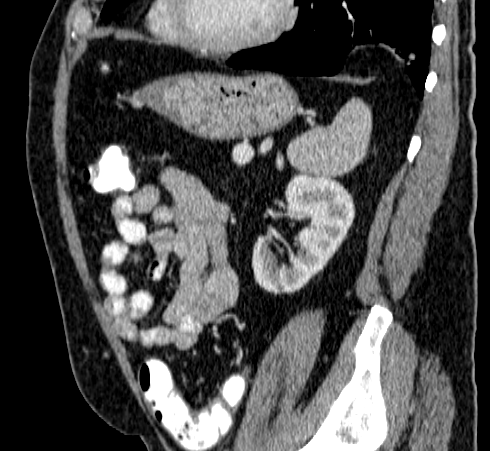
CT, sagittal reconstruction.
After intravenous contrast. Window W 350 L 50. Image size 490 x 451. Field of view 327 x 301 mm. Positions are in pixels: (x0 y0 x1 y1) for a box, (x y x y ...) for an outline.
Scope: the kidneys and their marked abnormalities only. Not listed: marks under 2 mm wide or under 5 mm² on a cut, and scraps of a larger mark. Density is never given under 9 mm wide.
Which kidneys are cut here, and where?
The left renal parenchyma is at (250 173 356 296).
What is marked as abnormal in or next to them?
- Left renal abnormality, at (277 286 284 293); under 5 mm on this cut.